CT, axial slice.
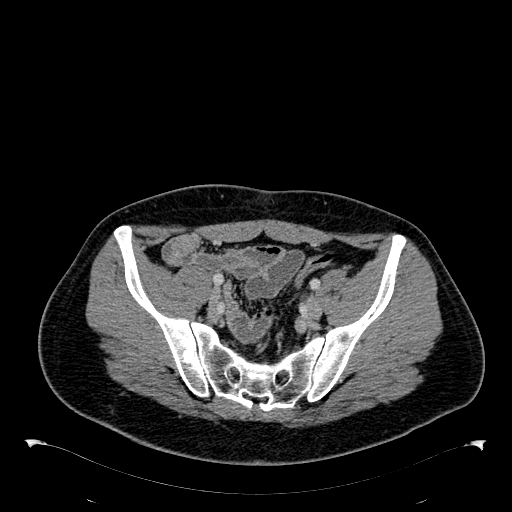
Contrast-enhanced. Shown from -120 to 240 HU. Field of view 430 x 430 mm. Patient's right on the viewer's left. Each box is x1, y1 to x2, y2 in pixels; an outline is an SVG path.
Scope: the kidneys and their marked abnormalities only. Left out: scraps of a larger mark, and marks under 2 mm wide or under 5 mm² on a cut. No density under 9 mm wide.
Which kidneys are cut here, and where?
The slice lies below the level of the kidneys, by about 12 cm; no kidney tissue is cut.
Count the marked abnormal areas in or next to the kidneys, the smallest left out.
None.